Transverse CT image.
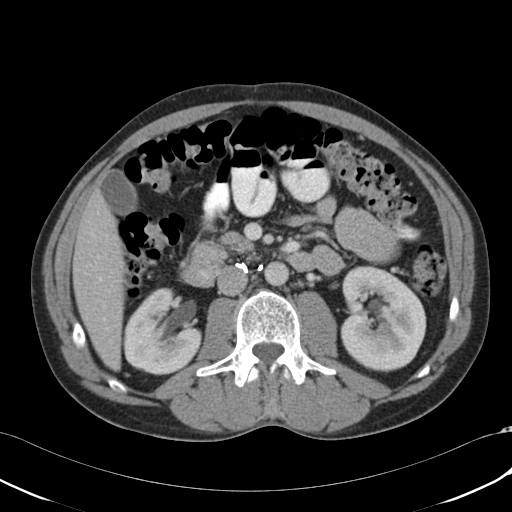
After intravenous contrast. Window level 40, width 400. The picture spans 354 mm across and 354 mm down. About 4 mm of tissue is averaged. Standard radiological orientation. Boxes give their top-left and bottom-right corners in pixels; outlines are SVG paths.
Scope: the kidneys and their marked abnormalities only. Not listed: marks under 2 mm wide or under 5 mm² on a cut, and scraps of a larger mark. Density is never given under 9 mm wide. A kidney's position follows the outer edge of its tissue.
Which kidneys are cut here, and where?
Right kidney tissue: outline M158 289H168L173 294L171 299L170 308L159 311L157 310L151 317L154 320V324L158 331L159 338L157 341L161 344L163 343L169 338L175 337L182 330L186 329H196L201 333L200 345L189 362L184 367L164 375L150 373L144 369L136 368L132 365L127 359L125 346V335L130 320L141 304L153 292Z, cut through its interpolar region. Left kidney tissue: outline M356 266H371L369 267L375 268L392 275L404 284L418 298L424 309L426 315V331L422 342L419 346L416 355L407 364L399 368L390 370H376L367 368L361 365L349 353L343 342V326L345 322L357 312L364 314L367 319L366 321L372 328L377 331L384 330L388 326L386 325L384 315L382 313V309L385 306L386 302L378 294L376 290L373 292L371 295L359 296V302L356 305L350 304L346 299L344 292L343 294V281L346 279L348 274L355 270L356 268L364 267Z.
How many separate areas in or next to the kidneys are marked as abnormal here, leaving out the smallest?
None.
No focal abnormality is marked in either kidney on this image.